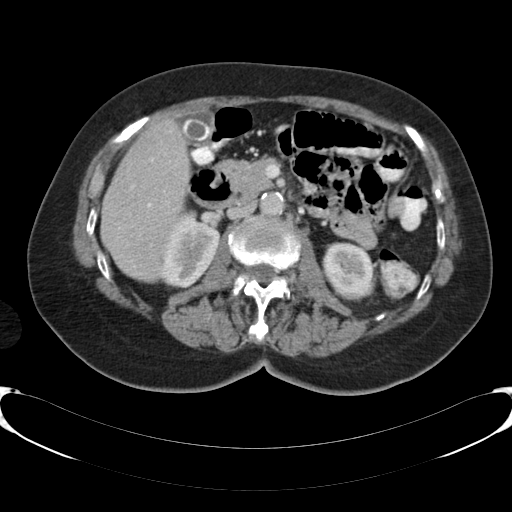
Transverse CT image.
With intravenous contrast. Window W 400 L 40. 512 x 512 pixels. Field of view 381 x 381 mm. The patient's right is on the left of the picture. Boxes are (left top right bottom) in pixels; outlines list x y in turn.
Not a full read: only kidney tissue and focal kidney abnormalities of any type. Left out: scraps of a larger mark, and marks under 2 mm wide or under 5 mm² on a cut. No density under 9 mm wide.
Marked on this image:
Right kidney tissue: outline (188 213 194 213 196 215 196 220 194 221 195 222 198 222 202 225 217 230 219 232 220 239 219 245 215 251 215 256 210 261 208 268 198 277 198 279 192 285 188 287 180 287 177 284 170 284 163 278 163 268 164 259 167 252 167 245 170 236 174 232 176 225 179 221); the slice crosses its upper third. Left kidney tissue: outline (336 243 348 243 354 245 355 247 363 250 366 253 370 259 371 266 373 266 375 278 375 283 373 285 373 283 372 283 371 289 369 291 359 295 343 294 330 281 329 277 326 274 325 258 329 250), cut through its lower third.
No abnormality is recorded in either kidney on this cut.